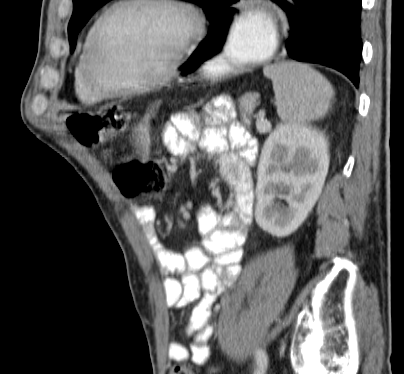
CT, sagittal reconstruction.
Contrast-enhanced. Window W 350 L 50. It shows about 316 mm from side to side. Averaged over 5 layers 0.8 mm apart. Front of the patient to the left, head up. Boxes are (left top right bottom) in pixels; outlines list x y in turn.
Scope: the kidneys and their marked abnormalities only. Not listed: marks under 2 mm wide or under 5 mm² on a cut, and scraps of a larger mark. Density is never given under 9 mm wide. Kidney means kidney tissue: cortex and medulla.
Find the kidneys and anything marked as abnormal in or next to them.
Left kidney (252 121 332 240).
No lesion is recorded in the left kidney on this cut.